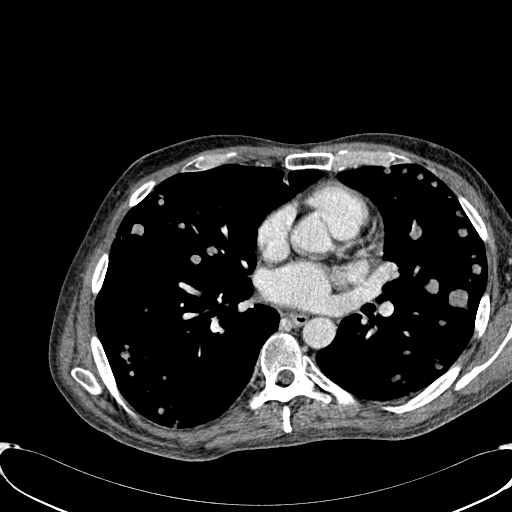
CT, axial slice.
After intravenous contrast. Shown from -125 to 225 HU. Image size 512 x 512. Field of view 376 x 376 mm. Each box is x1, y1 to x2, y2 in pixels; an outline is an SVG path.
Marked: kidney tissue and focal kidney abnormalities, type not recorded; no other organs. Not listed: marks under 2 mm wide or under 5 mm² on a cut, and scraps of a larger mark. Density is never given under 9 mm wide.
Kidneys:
This slice is roughly 14 cm above the level of the kidneys and shows no kidney.